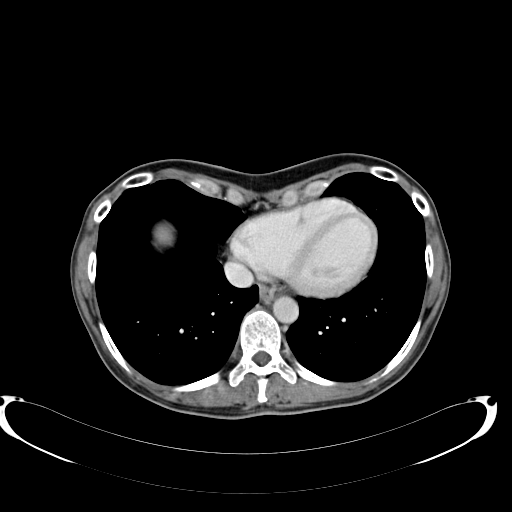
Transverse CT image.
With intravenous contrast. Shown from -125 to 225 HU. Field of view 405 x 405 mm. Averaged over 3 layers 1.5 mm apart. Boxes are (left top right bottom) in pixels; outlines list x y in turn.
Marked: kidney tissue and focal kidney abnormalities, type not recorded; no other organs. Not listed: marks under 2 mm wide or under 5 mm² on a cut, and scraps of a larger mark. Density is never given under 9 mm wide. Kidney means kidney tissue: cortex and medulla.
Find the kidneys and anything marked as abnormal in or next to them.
No kidney is on this slice, which lies roughly 6 cm above the level of the kidney.